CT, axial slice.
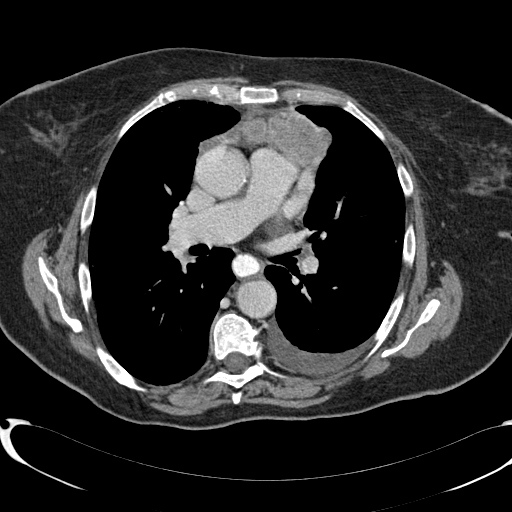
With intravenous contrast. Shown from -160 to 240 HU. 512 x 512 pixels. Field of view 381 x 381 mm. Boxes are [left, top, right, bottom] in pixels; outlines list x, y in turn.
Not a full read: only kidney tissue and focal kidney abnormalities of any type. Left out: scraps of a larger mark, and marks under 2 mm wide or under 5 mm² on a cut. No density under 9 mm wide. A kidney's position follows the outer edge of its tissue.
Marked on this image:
No kidney is on this slice, which lies about 13 cm above the level of the kidneys.